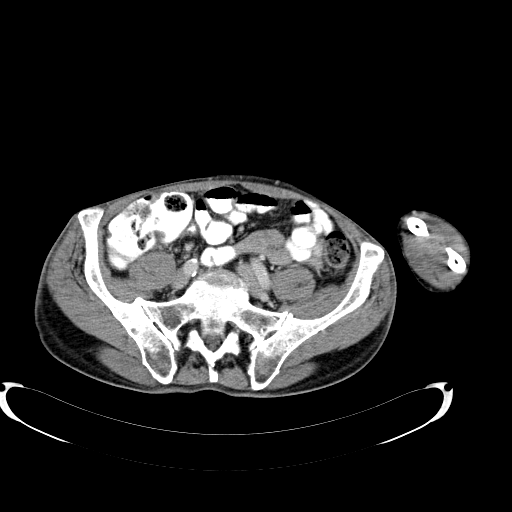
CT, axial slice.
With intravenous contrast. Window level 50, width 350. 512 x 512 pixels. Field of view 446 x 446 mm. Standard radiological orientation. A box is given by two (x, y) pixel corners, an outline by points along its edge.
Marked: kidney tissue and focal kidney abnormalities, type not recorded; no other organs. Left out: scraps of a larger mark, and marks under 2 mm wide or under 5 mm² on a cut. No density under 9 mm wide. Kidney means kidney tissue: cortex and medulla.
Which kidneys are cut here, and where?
This slice is about 6 cm below the level of the kidneys and shows no kidney.
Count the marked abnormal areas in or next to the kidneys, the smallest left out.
None.